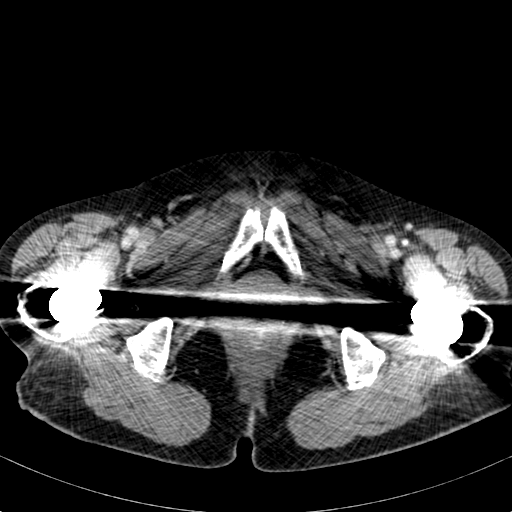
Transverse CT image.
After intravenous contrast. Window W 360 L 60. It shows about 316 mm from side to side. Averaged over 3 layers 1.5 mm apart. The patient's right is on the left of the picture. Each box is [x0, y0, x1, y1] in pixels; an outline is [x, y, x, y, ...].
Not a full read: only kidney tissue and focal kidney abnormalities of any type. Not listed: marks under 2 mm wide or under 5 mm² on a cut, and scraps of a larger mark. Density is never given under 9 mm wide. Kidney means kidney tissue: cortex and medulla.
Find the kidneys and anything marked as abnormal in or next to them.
No kidney is on this slice, which lies about 20 cm below the level of the kidneys.